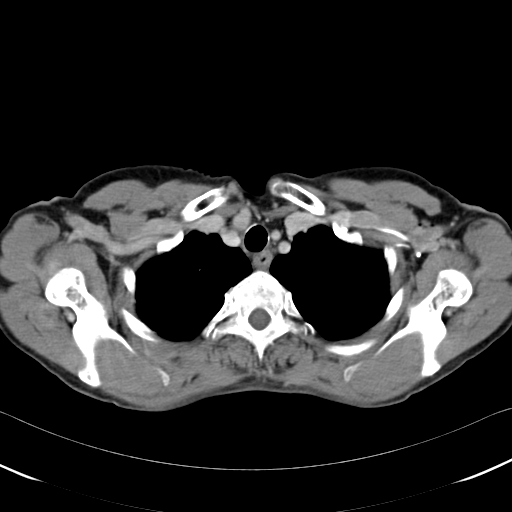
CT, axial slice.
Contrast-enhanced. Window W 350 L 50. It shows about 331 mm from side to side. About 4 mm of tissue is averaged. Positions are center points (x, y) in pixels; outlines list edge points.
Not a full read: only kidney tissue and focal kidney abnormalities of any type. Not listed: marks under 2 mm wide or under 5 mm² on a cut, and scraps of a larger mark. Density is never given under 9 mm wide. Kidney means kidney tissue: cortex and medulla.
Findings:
The slice lies above the level of the kidneys, by about 22 cm; no kidney tissue is cut.